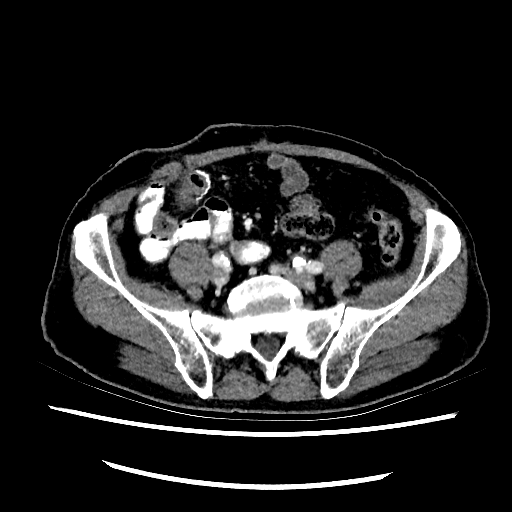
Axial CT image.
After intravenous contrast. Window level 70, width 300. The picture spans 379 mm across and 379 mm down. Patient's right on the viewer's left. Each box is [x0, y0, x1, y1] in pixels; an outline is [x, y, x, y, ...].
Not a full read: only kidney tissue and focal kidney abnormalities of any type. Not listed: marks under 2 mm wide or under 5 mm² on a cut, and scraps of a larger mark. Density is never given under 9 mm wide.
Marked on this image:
The slice lies below the level of the kidneys, by roughly 8 cm; no kidney tissue is cut.